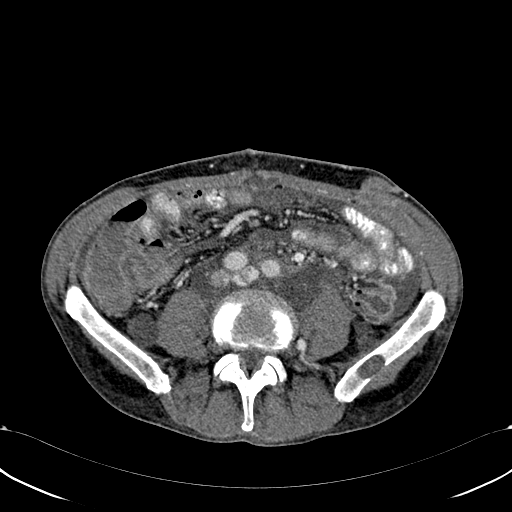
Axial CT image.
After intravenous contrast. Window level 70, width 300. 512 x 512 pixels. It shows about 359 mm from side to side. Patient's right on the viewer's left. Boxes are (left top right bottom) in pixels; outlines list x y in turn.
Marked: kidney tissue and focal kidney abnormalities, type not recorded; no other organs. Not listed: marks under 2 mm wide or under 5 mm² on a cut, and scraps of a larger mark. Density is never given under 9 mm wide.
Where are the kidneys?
This slice is less than 3 cm below the level of the kidney and shows no kidney.
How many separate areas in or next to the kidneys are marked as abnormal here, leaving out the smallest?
None.